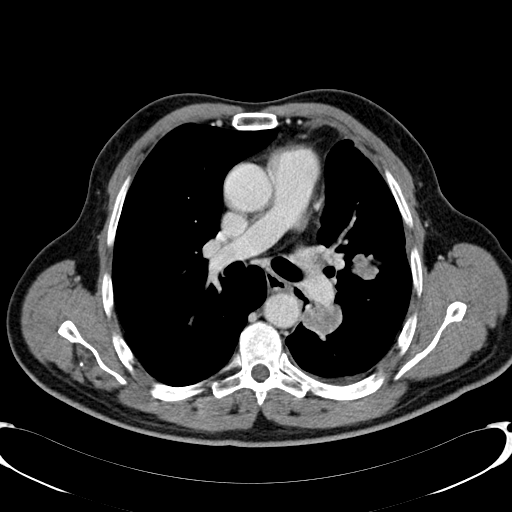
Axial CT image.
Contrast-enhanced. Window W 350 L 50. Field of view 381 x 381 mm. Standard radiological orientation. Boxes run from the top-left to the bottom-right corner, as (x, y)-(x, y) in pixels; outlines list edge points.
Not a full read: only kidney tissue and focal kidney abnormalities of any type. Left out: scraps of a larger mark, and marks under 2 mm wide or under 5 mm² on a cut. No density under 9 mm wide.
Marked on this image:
No kidney is on this slice, which lies about 17 cm above the level of the kidneys.